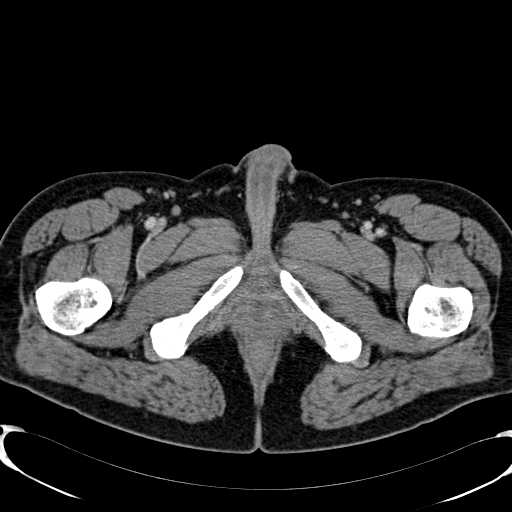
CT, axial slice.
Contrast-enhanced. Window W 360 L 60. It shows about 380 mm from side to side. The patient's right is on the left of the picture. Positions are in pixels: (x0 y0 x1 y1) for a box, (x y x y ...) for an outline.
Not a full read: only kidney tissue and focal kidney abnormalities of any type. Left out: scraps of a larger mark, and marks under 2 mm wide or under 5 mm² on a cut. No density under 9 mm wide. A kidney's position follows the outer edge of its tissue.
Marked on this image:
This slice is about 27 cm below the level of the kidneys and shows no kidney.